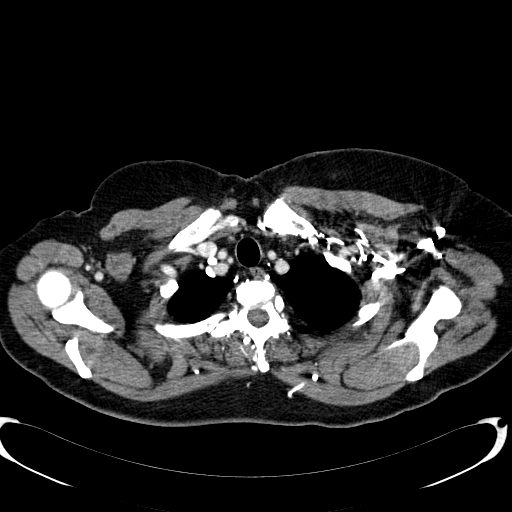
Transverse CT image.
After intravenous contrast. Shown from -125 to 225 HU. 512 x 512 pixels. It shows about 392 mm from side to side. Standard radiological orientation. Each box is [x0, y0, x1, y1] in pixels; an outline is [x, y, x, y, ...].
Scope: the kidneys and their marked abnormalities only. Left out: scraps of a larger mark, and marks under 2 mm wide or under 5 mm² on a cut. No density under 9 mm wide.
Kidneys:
The slice lies above the level of the kidneys, by about 27 cm; no kidney tissue is cut.